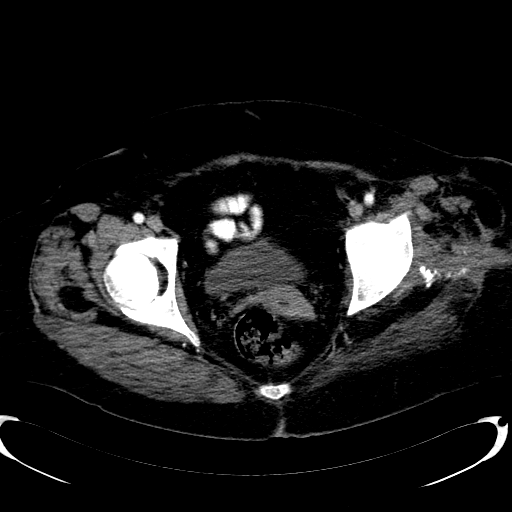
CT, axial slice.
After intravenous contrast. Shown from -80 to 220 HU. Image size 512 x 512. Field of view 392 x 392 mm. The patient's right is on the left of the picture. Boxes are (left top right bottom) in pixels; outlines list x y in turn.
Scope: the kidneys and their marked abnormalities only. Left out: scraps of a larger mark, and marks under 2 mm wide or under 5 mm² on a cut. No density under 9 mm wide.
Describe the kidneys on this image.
This slice is roughly 18 cm below the level of the kidneys and shows no kidney.